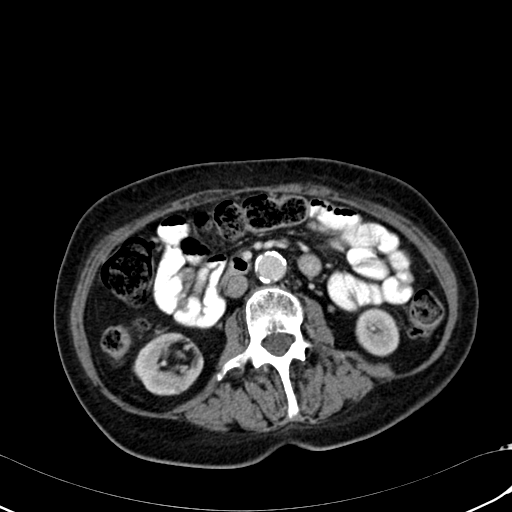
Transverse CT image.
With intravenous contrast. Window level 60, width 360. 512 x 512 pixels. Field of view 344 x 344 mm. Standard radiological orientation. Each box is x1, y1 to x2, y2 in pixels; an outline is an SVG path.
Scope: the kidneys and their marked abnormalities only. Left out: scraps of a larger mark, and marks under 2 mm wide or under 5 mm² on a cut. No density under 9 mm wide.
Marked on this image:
Right kidney x1=132 y1=331 x2=205 y2=396. The left renal parenchyma is at x1=354 y1=308 x2=401 y2=358; the slice crosses its lower pole.